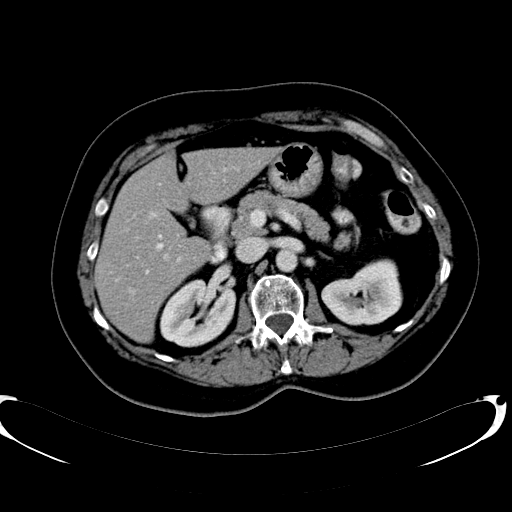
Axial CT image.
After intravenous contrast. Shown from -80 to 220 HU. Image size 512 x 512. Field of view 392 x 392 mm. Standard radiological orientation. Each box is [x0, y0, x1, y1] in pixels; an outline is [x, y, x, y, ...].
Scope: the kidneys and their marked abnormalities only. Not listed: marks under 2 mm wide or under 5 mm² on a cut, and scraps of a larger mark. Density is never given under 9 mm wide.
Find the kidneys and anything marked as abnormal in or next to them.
Right kidney tissue: [159, 278, 237, 348], cut through its middle third. Left kidney [319, 259, 404, 327], at the level of its upper third.
No lesion is recorded in either kidney on this cut.